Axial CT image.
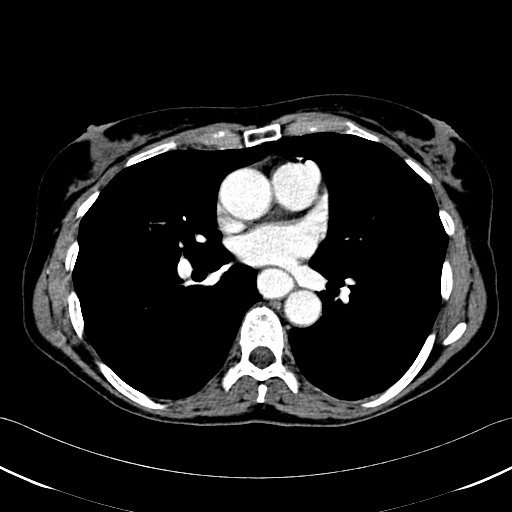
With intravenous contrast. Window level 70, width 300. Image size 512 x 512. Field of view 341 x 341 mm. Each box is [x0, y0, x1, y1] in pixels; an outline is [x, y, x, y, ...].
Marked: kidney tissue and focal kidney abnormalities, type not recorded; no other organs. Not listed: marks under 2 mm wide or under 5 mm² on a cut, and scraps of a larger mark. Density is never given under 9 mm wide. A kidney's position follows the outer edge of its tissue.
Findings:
This slice is roughly 9 cm above the level of the kidneys and shows no kidney.